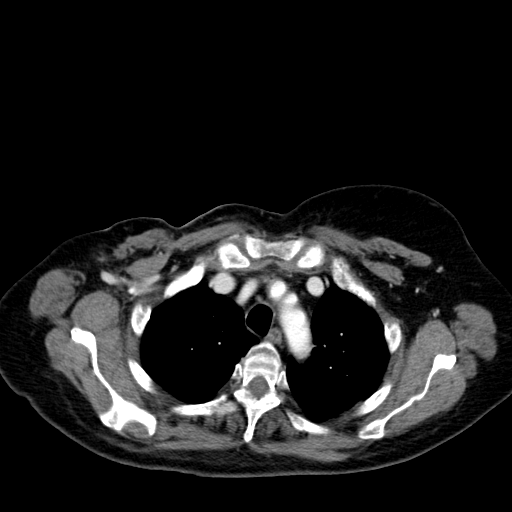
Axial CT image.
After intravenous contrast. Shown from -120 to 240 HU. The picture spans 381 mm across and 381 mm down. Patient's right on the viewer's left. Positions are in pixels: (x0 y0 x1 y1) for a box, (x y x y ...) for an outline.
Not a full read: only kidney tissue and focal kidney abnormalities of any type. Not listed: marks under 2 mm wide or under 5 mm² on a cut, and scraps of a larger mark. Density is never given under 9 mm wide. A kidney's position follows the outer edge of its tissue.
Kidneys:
This slice is about 17 cm above the level of the kidneys and shows no kidney.